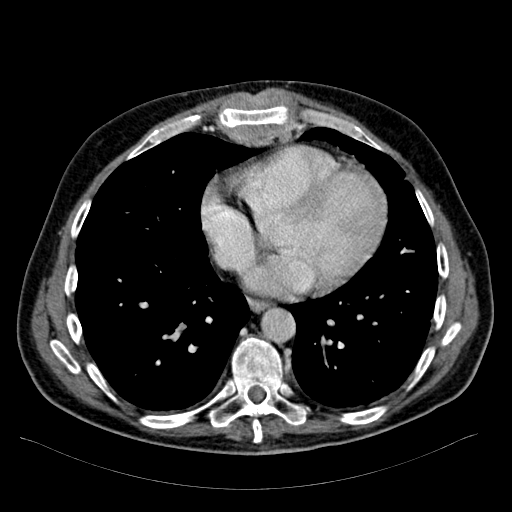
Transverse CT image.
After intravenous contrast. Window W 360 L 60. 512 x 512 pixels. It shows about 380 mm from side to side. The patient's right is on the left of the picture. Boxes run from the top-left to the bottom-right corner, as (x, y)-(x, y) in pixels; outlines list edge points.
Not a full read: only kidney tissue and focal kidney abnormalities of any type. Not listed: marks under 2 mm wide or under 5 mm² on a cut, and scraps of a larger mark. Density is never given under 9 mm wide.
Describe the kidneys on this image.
The slice lies above the level of the kidneys, by about 9 cm; no kidney tissue is cut.